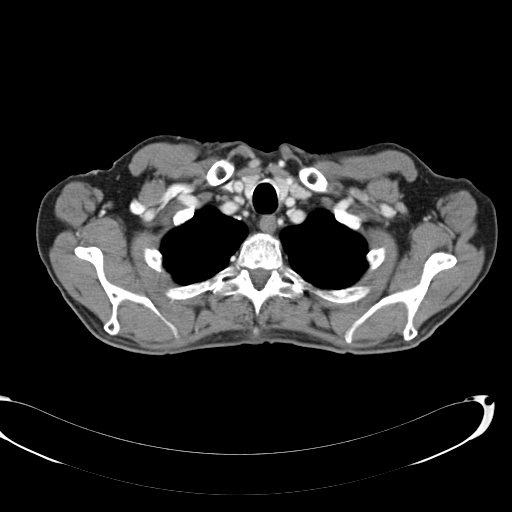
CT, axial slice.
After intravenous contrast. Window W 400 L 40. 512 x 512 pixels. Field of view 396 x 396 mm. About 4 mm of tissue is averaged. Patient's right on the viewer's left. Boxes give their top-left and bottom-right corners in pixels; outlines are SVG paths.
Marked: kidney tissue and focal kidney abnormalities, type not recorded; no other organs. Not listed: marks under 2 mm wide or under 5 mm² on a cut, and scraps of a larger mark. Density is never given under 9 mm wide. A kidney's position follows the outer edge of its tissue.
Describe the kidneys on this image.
No kidney is on this slice, which lies roughly 25 cm above the level of the kidney.